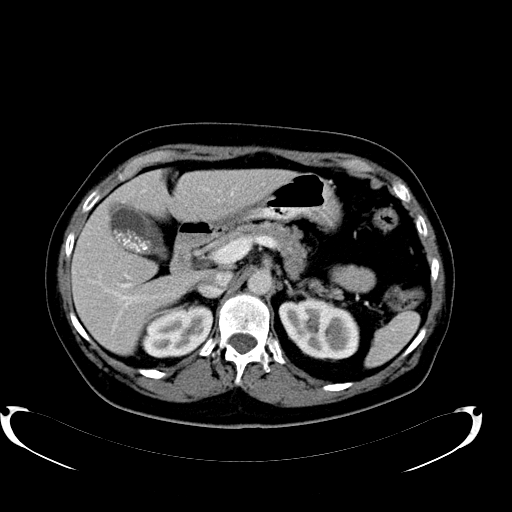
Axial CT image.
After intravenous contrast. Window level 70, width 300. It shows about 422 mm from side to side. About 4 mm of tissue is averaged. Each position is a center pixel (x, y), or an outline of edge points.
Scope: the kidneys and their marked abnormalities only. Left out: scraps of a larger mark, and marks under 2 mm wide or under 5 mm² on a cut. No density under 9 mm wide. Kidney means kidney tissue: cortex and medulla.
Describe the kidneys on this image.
Right kidney tissue: outline (192, 307) (204, 307) (209, 309) (213, 316) (211, 329) (206, 339) (202, 341) (193, 351) (186, 355) (181, 355) (180, 357) (173, 357) (172, 355) (171, 355) (170, 357) (159, 358) (150, 355) (144, 348) (144, 339) (146, 338) (148, 333) (148, 326) (155, 319) (157, 319) (161, 315) (172, 311) (173, 309) (181, 308) (186, 309) (187, 311) (189, 308), at the level of its upper third. Left kidney tissue: outline (308, 300) (322, 301) (333, 308) (343, 309) (344, 311) (351, 314) (355, 323) (358, 326) (359, 336) (358, 347) (352, 355) (342, 359) (315, 358) (303, 352) (290, 339) (283, 324) (281, 323) (279, 308) (283, 303) (286, 302) (300, 303), at the level of its upper third.
No focal abnormality is marked in either kidney on this image.